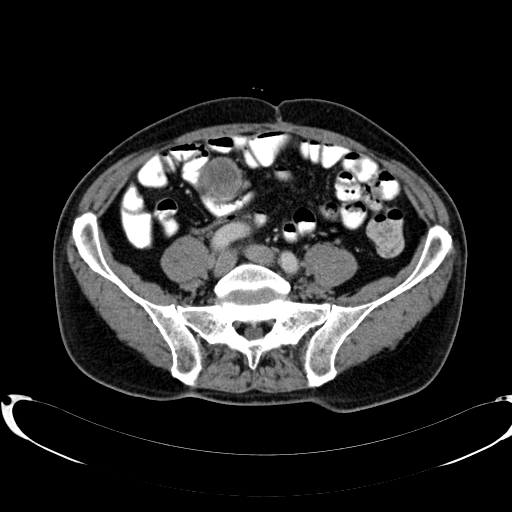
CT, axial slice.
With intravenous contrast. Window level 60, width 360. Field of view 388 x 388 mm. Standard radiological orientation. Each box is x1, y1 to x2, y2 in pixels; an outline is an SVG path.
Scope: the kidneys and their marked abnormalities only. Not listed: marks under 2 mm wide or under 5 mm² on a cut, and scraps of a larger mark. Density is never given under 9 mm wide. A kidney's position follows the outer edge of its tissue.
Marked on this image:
No kidney is on this slice, which lies about 4 cm below the level of the kidneys.